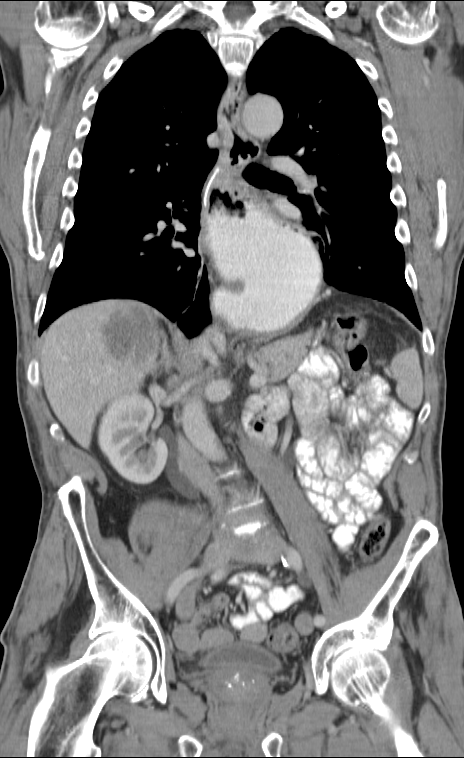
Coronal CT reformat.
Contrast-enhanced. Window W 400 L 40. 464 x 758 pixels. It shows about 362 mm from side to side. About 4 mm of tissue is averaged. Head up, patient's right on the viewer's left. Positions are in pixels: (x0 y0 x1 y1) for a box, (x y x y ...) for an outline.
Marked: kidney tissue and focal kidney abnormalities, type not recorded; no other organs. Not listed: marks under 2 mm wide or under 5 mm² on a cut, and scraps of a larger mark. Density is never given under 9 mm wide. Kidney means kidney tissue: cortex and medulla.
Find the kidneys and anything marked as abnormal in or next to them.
Right kidney (96 390 170 487). No left kidney on this image.
No focal lesion is recorded in the right kidney on this cut.